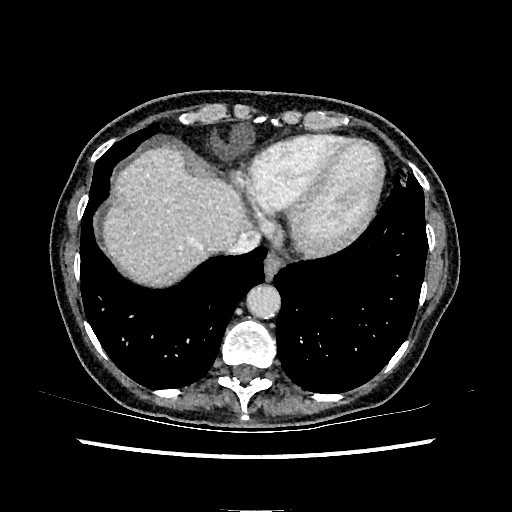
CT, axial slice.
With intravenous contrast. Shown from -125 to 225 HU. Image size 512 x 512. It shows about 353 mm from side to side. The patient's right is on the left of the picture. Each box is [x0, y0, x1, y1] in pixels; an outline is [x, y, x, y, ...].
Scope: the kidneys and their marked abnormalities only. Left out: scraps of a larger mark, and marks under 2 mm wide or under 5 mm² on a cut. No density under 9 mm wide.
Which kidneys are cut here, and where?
This slice is about 5 cm above the level of the kidneys and shows no kidney.
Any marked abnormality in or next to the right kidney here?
No.
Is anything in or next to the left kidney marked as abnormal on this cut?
No.